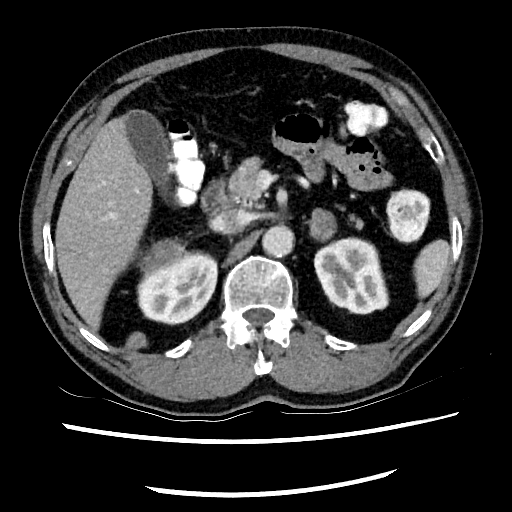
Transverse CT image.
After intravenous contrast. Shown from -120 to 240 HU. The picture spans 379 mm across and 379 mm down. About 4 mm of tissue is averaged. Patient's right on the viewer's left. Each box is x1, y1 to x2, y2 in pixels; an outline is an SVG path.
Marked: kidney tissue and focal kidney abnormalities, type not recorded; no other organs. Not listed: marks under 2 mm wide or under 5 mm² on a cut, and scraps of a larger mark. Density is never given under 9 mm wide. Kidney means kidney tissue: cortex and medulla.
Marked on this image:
Right kidney tissue: outline M191 253L201 254L209 257L214 261L217 266L216 283L212 295L207 303L195 316L183 322L169 324L166 322L156 321L148 318L144 314L139 303V289L141 281L152 271L170 263L176 262Z. Left kidney tissue: outline M349 238L365 240L366 242L370 243L377 251L382 277L384 278L386 292L388 293V304L386 305V307L382 309H375L373 312L366 314H358L351 312L346 308L338 307L328 299L326 293L324 292L322 283L317 277L316 268L314 265L317 251L321 250L323 247L329 246L332 243L337 242L338 240Z, cut through its upper pole.
Mass next to the right kidney, 3.2 x 2.0 cm, at x1=143 y1=239 x2=183 y2=273; probably adrenal; mean about 55 HU, hypodense to the adjacent parenchyma (175 HU).
No focal abnormality is marked in the left kidney on this image.